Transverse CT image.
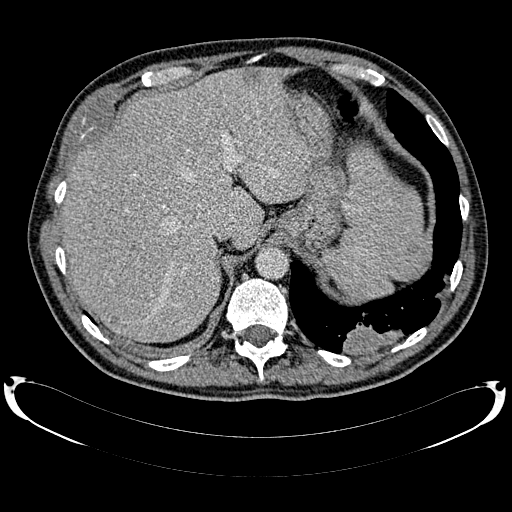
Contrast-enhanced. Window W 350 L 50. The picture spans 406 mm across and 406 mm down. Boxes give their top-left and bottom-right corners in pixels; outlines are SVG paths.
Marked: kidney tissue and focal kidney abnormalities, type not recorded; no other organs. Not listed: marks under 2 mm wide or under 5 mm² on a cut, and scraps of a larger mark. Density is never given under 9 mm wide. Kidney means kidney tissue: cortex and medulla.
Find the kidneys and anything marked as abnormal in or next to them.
No kidney is on this slice, which lies less than 3 cm above the level of the kidneys.